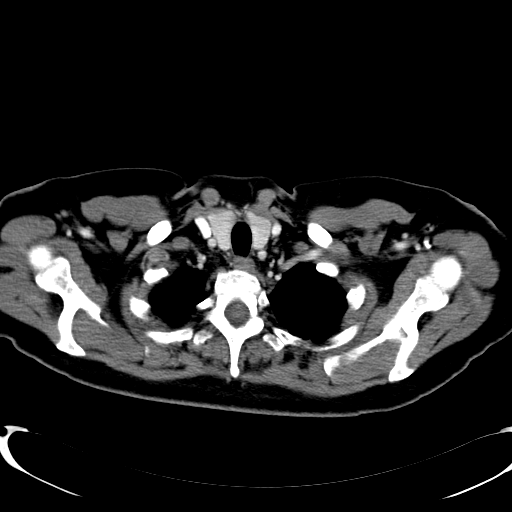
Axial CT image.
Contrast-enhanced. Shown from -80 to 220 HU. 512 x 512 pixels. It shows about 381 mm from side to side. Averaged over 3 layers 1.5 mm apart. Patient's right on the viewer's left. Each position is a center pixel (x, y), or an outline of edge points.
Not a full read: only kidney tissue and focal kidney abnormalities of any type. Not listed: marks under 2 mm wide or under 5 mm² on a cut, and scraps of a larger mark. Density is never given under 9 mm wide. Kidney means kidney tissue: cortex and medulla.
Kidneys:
The slice lies above the level of the kidneys, by roughly 24 cm; no kidney tissue is cut.